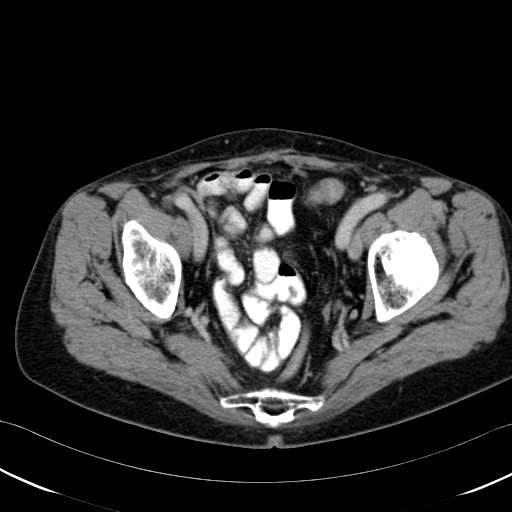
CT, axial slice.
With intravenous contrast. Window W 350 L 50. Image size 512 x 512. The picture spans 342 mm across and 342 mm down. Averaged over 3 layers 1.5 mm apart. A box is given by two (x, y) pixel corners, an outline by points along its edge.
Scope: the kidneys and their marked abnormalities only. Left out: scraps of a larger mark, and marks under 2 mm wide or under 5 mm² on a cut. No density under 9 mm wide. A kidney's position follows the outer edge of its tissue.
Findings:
The slice lies below the level of the kidneys, by roughly 11 cm; no kidney tissue is cut.